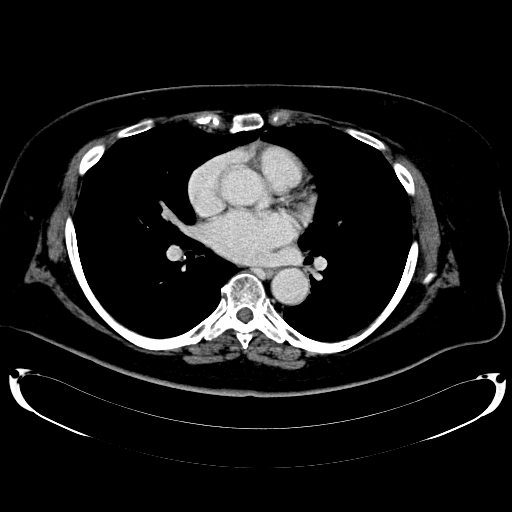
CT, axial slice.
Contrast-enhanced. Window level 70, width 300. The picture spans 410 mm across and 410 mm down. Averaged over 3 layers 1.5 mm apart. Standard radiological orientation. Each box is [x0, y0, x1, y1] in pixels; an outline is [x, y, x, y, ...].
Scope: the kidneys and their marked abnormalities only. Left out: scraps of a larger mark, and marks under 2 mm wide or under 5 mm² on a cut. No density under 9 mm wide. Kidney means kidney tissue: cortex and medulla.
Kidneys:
The slice lies above the level of the kidney, by about 18 cm; no kidney tissue is cut.